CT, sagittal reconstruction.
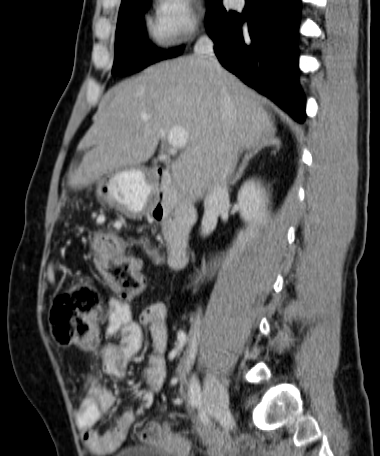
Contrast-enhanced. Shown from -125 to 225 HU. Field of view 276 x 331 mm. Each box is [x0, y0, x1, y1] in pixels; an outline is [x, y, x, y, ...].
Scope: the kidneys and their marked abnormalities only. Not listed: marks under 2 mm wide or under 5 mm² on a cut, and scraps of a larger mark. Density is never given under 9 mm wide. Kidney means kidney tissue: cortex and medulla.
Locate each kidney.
Right kidney tissue: [214, 177, 273, 269].
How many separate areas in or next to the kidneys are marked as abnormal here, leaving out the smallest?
None.
No focal abnormality is marked in the right kidney on this image.